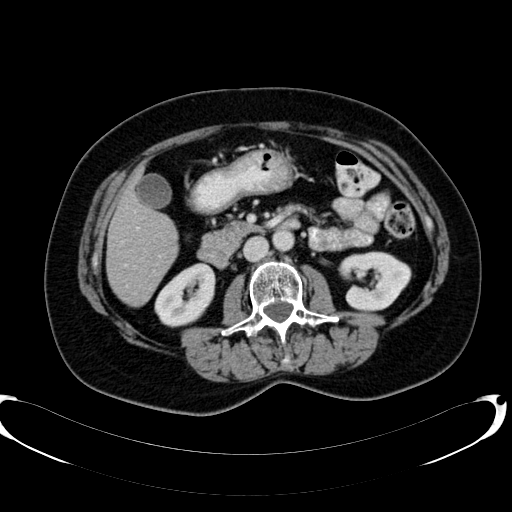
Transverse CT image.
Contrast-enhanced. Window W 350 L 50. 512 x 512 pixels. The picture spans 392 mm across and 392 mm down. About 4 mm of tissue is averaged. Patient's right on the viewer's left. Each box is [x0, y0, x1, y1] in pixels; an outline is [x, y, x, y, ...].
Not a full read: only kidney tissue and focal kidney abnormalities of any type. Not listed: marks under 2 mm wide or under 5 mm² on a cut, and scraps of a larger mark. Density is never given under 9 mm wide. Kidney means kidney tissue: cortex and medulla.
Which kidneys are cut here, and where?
Right kidney tissue: [153, 261, 218, 329], cut through its lower third. The left renal parenchyma is at [338, 250, 413, 314], at the level of its middle third.
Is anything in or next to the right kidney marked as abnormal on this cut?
No. No abnormality is recorded in the right kidney on this cut.
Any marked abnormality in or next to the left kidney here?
No. The left kidney shows no marked abnormality here.